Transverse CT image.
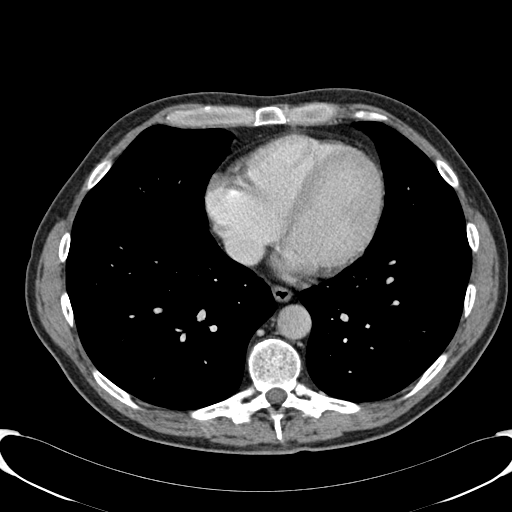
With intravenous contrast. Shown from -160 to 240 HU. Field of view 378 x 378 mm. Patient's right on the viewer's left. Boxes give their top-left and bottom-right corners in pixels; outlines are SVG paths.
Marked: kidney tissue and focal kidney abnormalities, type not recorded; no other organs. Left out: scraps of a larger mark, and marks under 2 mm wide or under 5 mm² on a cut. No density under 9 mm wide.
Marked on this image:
No kidney is on this slice, which lies roughly 9 cm above the level of the kidney.